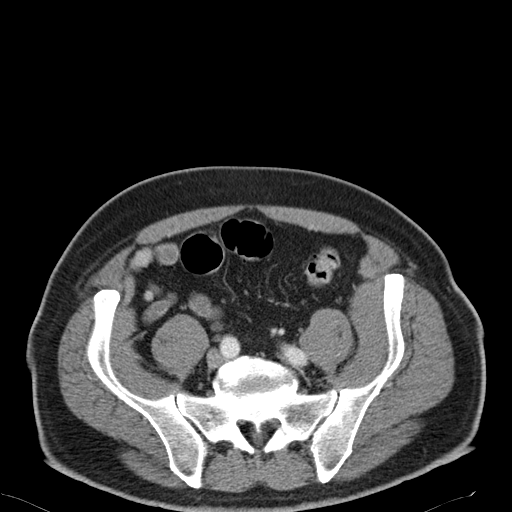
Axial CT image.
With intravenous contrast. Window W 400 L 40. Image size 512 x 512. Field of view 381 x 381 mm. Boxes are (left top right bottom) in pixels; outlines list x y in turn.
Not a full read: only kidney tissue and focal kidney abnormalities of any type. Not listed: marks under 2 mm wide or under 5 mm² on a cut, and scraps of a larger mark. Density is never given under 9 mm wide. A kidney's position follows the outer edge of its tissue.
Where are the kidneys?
No kidney is on this slice, which lies roughly 10 cm below the level of the kidneys.
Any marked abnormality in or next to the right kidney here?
No.
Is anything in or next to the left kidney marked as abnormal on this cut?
No.